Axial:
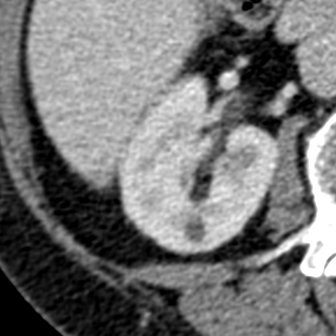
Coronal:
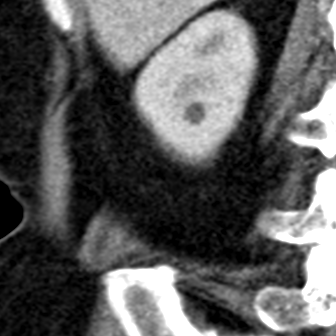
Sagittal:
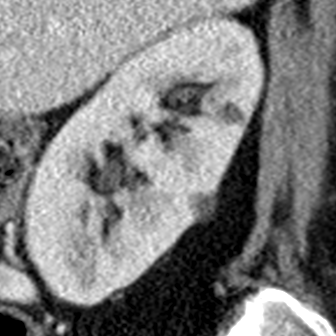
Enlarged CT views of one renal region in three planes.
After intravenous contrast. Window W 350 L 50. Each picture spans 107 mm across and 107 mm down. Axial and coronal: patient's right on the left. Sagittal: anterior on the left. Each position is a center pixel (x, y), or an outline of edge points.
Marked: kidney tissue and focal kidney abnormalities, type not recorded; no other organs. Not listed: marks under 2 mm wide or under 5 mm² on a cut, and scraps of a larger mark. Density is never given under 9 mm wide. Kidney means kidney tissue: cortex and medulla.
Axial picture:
Right kidney tissue: outline (188, 77) (201, 77) (206, 86) (205, 122) (199, 133) (199, 155) (194, 160) (191, 172) (187, 176) (187, 180) (191, 183) (192, 198) (194, 200) (200, 200) (209, 193) (214, 176) (219, 170) (224, 150) (228, 148) (228, 143) (233, 132) (241, 129) (245, 125) (256, 126) (259, 131) (266, 133) (268, 137) (274, 141) (277, 150) (274, 175) (268, 184) (263, 201) (259, 204) (257, 210) (249, 217) (244, 228) (242, 228) (236, 236) (224, 241) (222, 245) (212, 250) (207, 250) (202, 254) (178, 254) (171, 249) (160, 246) (155, 239) (144, 235) (131, 221) (128, 212) (124, 210) (124, 198) (121, 185) (123, 154) (132, 139) (133, 132) (139, 127) (140, 122) (146, 117) (151, 107) (174, 86) (184, 82).
- 8 x 6 mm focal lesion of the right kidney, posterior part, at center (195, 229).
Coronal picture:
Right kidney tissue: outline (217, 9) (233, 10) (246, 21) (253, 37) (256, 60) (241, 112) (233, 128) (210, 157) (198, 161) (182, 156) (157, 136) (139, 111) (136, 102) (136, 86) (141, 73) (160, 50) (171, 43) (195, 21).
Focal lesion of the right kidney, 7 x 7 mm, at center (194, 113).
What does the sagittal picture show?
Right kidney tissue: outline (212, 20) (233, 21) (247, 28) (256, 39) (259, 58) (264, 67) (263, 86) (254, 114) (245, 120) (247, 121) (239, 136) (234, 157) (229, 162) (226, 171) (215, 189) (206, 194) (198, 194) (193, 199) (192, 206) (195, 222) (185, 229) (177, 238) (174, 245) (157, 261) (151, 264) (133, 282) (104, 299) (99, 304) (93, 306) (69, 304) (50, 289) (33, 260) (29, 246) (29, 200) (35, 178) (44, 156) (53, 139) (58, 135) (68, 120) (100, 91) (115, 72) (132, 57) (177, 31) (190, 28) (204, 21).
Focal lesion of the right kidney, posterior interpolar region, 10 x 7 mm, at center (203, 207).
The right kidney has a focal lesion of 9 x 7 mm, posterior upper pole, at center (230, 113).
The focal lesion at center (195, 229) (axial), center (194, 113) (coronal) and center (230, 113) (sagittal) is one and the same: right kidney, posterior upper pole, 7 mm wide, 9 mm deep and 7 mm tall on these cuts.